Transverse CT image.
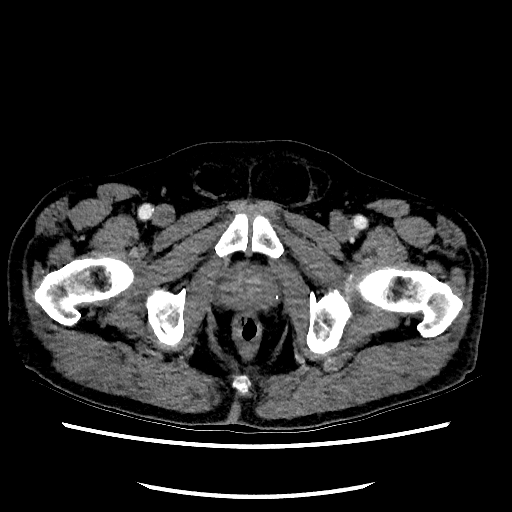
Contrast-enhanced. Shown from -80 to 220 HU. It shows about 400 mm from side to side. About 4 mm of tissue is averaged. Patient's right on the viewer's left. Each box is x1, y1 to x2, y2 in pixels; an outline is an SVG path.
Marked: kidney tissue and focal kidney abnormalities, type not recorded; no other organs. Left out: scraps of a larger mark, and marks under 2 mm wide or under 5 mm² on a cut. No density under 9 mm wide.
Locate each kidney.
This slice is roughly 21 cm below the level of the kidneys and shows no kidney.
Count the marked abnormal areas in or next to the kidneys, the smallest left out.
None.